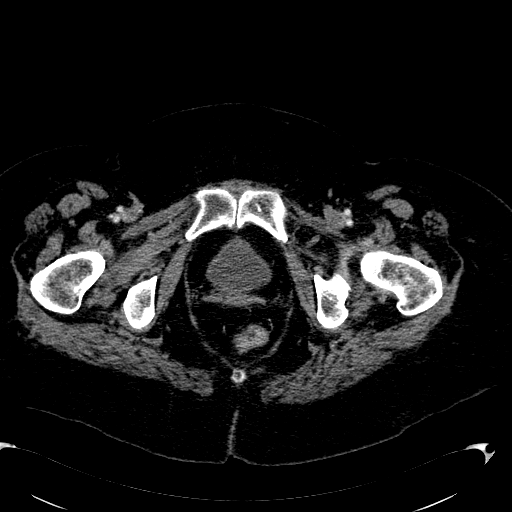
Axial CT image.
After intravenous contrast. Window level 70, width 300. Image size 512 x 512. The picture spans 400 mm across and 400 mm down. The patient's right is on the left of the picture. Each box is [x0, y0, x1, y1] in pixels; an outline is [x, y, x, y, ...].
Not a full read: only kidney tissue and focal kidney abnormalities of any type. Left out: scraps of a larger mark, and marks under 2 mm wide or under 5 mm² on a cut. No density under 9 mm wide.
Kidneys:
This slice is about 20 cm below the level of the kidneys and shows no kidney.